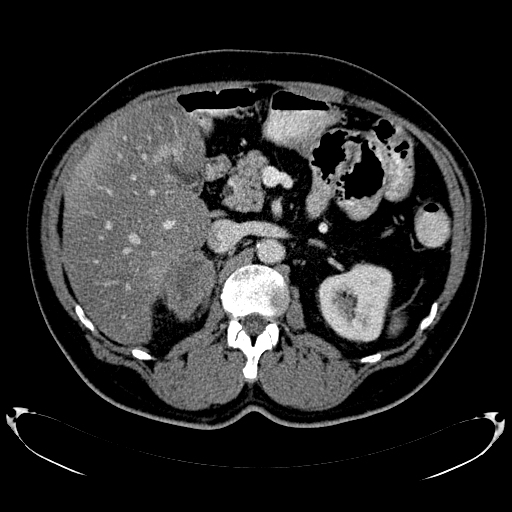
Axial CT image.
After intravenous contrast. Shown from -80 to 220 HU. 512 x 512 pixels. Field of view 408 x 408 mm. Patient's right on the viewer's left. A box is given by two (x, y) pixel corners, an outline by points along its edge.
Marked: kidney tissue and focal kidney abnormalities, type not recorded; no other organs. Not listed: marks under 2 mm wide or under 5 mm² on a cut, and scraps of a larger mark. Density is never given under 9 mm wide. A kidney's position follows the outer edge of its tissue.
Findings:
No right kidney on this image. Left kidney (317, 262)-(395, 344), cut through its upper pole.
No focal abnormality is marked in the left kidney on this image.